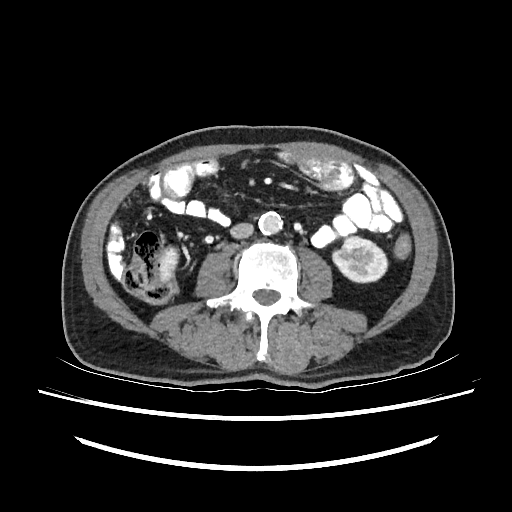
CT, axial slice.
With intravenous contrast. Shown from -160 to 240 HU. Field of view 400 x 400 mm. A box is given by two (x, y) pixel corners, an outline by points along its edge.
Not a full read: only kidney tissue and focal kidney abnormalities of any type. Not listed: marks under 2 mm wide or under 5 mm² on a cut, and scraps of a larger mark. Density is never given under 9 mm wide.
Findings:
The right kidney is not seen on this cut. Left kidney tissue: outline (349, 237) (362, 237) (378, 245) (386, 252) (388, 266) (385, 273) (380, 278) (372, 282) (357, 282) (351, 280) (349, 277) (346, 277) (341, 272) (334, 258) (332, 261) (334, 250) (338, 250) (342, 246) (343, 242), at the level of its lower pole.
No focal abnormality is marked in the left kidney on this image.